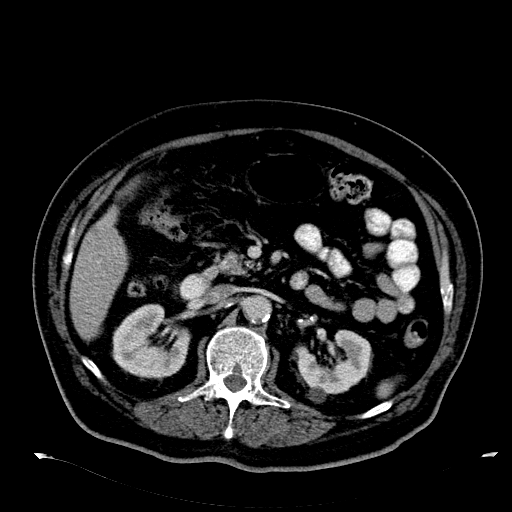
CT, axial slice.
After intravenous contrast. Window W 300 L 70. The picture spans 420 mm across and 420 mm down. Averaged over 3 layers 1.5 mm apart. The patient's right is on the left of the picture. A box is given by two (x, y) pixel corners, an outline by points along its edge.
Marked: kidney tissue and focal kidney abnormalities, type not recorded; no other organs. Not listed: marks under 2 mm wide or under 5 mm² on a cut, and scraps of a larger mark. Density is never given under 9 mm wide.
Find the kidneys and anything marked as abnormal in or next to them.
Right kidney tissue: (111, 302)-(192, 380), at the level of its mid portion. Left kidney tissue: outline (338, 330) (350, 330) (351, 332) (354, 332) (362, 336) (364, 339) (368, 341) (371, 345) (371, 366) (369, 367) (368, 372) (364, 376) (364, 378) (356, 385) (352, 386) (349, 390) (345, 391) (344, 393) (328, 394) (324, 388) (318, 386) (310, 387) (305, 382) (299, 371) (299, 367) (297, 366) (297, 361) (299, 360) (300, 357) (298, 353) (295, 351) (297, 346) (305, 345) (307, 349) (310, 351) (310, 353) (316, 357) (316, 360) (320, 366) (332, 369) (336, 364) (346, 359) (345, 352) (340, 347) (336, 346) (334, 343) (334, 335), cut through its mid portion.
0.9 x 0.8 cm focal lesion of the left kidney, medial part, at (289, 350)-(301, 362).
1.9 x 1.5 cm focal lesion of the left kidney, posteromedial part, at (304, 385)-(329, 405); average density 15 HU, lower than the kidney tissue beside it (about 125 HU).